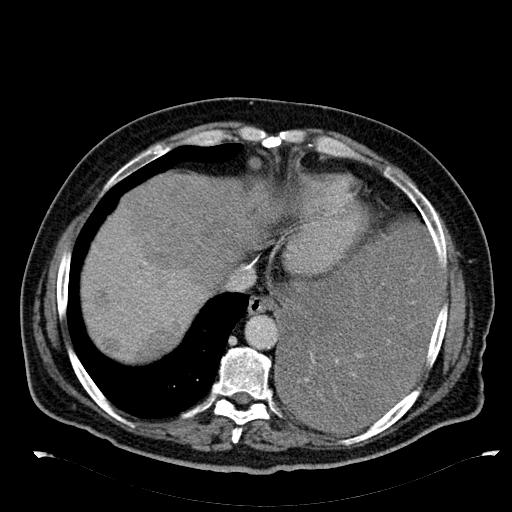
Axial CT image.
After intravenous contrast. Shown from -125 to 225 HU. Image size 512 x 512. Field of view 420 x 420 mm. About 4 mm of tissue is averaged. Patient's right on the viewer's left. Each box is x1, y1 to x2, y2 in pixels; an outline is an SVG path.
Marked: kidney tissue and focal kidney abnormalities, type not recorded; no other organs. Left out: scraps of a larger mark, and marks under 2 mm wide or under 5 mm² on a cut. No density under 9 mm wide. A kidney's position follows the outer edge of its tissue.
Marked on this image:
No kidney is on this slice, which lies roughly 9 cm above the level of the kidneys.